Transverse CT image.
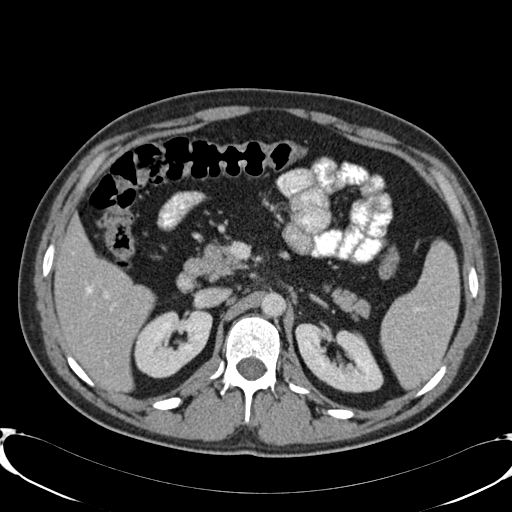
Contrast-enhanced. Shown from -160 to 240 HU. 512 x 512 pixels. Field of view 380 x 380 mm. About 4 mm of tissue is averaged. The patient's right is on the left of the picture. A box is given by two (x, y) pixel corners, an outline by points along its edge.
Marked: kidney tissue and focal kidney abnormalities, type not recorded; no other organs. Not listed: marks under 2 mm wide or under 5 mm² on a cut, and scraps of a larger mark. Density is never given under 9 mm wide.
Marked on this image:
Right kidney tissue: outline (194, 312) (208, 313) (212, 316) (213, 319) (209, 338) (202, 350) (169, 377) (154, 378) (150, 377) (149, 374) (142, 371) (138, 366) (136, 358) (136, 345) (139, 335) (142, 331) (158, 317) (166, 313) (175, 313) (180, 320) (179, 329) (164, 344) (164, 346) (168, 349) (174, 350) (189, 337) (189, 322). Left kidney tissue: outline (301, 324) (314, 325) (323, 330) (321, 347) (325, 350) (326, 356) (334, 364) (338, 366) (344, 366) (345, 368) (350, 364) (352, 365) (354, 363) (350, 360) (348, 355) (345, 353) (344, 349) (338, 344) (337, 334) (344, 330) (346, 332) (352, 332) (358, 335) (368, 346) (369, 351) (371, 352) (373, 359) (376, 362) (377, 368) (383, 376) (383, 381) (380, 388) (375, 391) (352, 393) (331, 387) (330, 385) (319, 379) (317, 376) (315, 376) (314, 373) (306, 365) (302, 355) (299, 352) (299, 347) (296, 340) (296, 329).
The right kidney shows no marked lesion here.